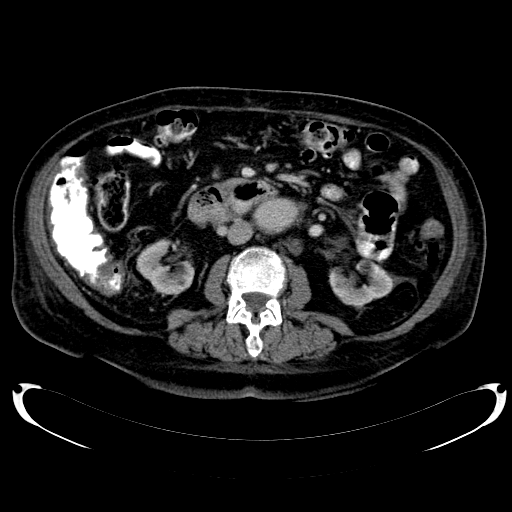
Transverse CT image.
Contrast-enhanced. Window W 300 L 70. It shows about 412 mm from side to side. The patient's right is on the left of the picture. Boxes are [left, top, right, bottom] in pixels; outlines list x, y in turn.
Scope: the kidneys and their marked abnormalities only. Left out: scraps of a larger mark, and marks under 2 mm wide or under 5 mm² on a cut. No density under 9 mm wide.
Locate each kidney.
Right kidney [135, 238, 196, 297]. Left kidney tissue: outline [371, 262, 382, 268, 390, 277, 390, 279, 393, 282, 393, 288, 391, 291, 385, 297, 374, 299, 372, 302, 365, 304, 363, 307, 355, 307, 351, 304, 344, 303, 333, 292, 331, 284, 329, 283, 329, 273, 334, 271, 337, 274, 341, 271, 346, 277, 354, 278, 356, 287, 361, 287, 363, 285, 369, 284, 370, 278, 366, 273, 369, 272, 372, 267].
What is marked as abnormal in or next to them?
- 5 mm abnormality of the right kidney, posteromedial part, at [177, 281, 185, 287].
- Abnormality of the right kidney, at [179, 268, 185, 275]; seen only at its margin on this cut.
- Left renal abnormality, at [332, 268, 340, 275]; seen only at its margin on this cut.
- 12 mm abnormality of the left kidney, anterior part, at [358, 259, 373, 275]; about 10 HU inside, near water density, darker than the nearby kidney tissue (about 90 HU).